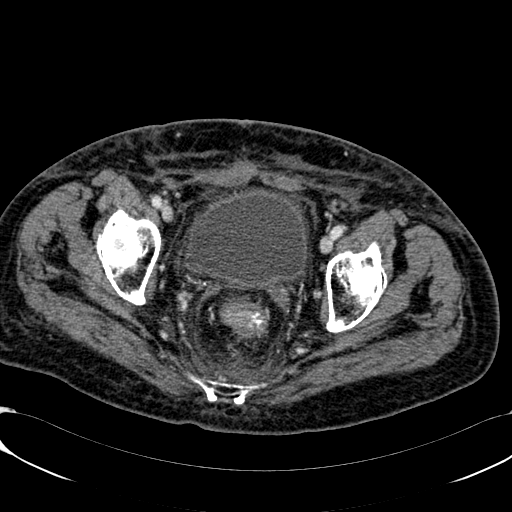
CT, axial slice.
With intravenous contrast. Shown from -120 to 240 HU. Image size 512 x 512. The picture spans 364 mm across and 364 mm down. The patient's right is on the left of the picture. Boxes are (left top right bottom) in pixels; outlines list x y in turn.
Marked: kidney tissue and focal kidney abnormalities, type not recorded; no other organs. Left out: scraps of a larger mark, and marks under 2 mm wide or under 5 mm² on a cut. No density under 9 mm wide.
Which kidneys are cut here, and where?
The slice lies below the level of the kidneys, by roughly 13 cm; no kidney tissue is cut.
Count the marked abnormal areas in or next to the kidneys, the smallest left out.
None.